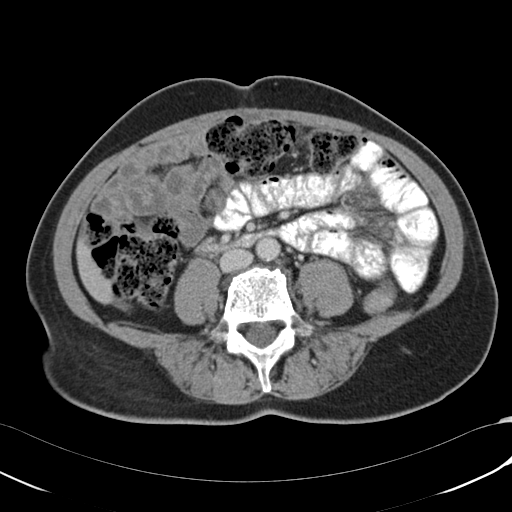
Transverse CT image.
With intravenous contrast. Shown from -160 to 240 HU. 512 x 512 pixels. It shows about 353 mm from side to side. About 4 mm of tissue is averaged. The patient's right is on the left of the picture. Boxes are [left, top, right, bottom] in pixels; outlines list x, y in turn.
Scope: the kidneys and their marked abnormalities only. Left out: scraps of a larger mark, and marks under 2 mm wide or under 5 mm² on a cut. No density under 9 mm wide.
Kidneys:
This slice is less than 3 cm below the level of the kidneys and shows no kidney.